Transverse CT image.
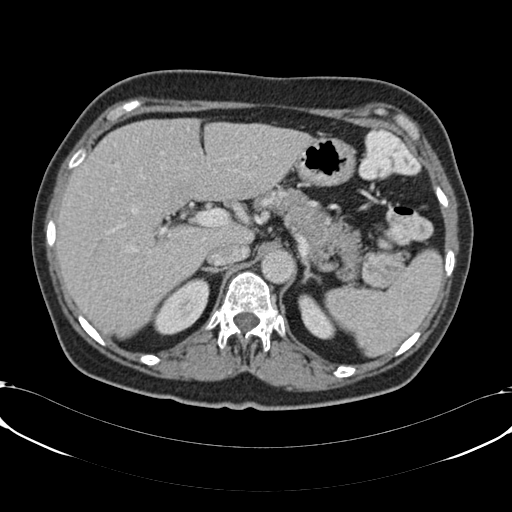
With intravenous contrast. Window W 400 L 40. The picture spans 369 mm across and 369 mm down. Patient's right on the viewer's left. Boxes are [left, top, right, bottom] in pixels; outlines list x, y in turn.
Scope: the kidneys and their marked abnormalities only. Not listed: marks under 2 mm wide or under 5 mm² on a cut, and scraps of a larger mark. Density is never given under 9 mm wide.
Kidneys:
The right renal parenchyma is at [153, 277, 210, 337], cut through its upper pole. Left kidney [296, 293, 336, 342], cut through its upper pole.
No abnormality is recorded in either kidney on this cut.